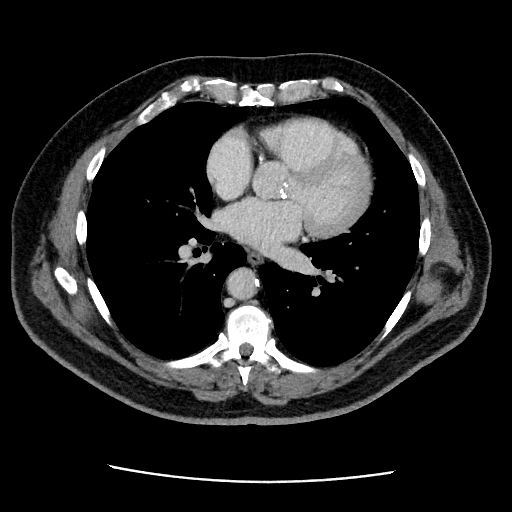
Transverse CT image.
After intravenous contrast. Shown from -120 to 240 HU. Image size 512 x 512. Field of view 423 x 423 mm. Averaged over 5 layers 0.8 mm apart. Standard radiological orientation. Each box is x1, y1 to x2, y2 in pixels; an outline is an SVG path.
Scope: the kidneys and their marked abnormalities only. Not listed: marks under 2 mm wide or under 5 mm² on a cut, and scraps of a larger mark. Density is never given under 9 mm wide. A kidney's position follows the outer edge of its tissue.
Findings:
The slice lies above the level of the kidneys, by about 12 cm; no kidney tissue is cut.